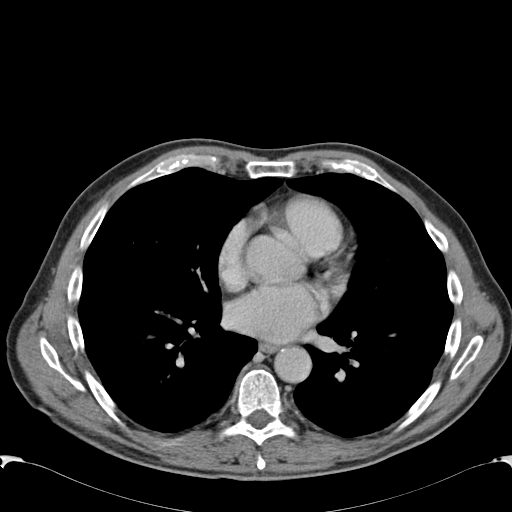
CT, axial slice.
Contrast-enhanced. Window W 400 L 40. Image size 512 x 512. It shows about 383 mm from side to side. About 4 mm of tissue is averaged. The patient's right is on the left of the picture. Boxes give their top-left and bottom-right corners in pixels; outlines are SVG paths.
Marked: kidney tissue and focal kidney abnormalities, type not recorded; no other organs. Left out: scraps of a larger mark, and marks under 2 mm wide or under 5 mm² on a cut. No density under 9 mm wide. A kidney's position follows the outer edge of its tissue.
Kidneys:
No kidney is on this slice, which lies roughly 10 cm above the level of the kidneys.